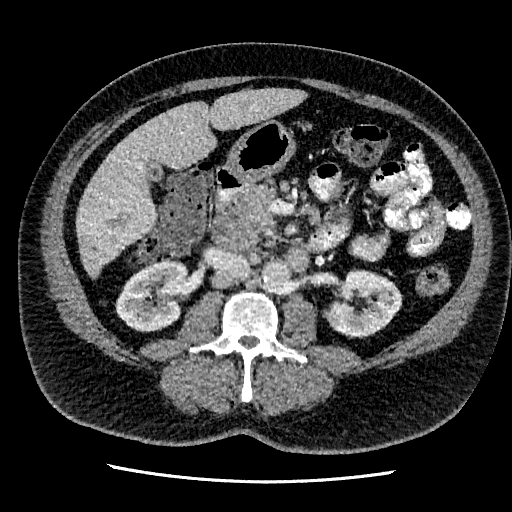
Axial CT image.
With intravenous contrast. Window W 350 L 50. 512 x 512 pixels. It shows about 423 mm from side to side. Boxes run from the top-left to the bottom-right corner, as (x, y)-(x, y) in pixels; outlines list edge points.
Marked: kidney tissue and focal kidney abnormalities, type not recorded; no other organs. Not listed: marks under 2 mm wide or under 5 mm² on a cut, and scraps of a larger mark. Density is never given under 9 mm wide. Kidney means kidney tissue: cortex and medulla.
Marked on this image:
Right kidney tissue: outline (164, 261) (175, 261) (183, 263) (182, 264) (186, 267) (187, 270) (186, 281) (181, 285) (167, 285) (163, 281) (159, 283) (151, 290) (150, 296) (146, 299) (146, 301) (150, 305) (155, 306) (158, 302) (163, 299) (176, 300) (180, 308) (180, 316) (172, 324) (165, 326) (161, 329) (148, 331) (137, 330) (128, 325) (124, 320) (120, 318) (116, 311) (116, 302) (129, 279) (135, 274) (144, 270) (145, 268); the slice crosses its interpolar region. Left kidney tissue: outline (351, 271) (368, 271) (384, 277) (395, 284) (399, 292) (402, 294) (401, 310) (396, 314) (392, 321) (378, 333) (365, 336) (364, 338) (356, 338) (355, 336) (349, 336) (338, 332) (330, 326) (329, 321) (324, 316) (324, 311) (328, 310) (329, 307) (333, 305) (349, 305) (355, 307) (358, 311) (362, 312) (363, 310) (373, 306) (376, 300) (378, 299) (375, 295) (360, 294) (356, 290) (345, 289) (346, 277); the slice crosses its interpolar region.
The right kidney shows no marked abnormality here.